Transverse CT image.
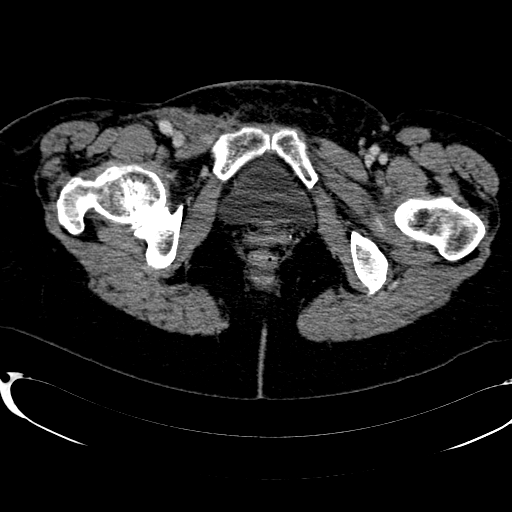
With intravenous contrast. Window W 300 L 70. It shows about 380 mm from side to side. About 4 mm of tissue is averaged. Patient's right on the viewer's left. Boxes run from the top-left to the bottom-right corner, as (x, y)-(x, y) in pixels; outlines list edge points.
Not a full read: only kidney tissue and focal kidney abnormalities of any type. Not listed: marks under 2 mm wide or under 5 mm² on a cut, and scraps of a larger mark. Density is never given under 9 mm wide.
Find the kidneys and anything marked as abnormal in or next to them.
No kidney is on this slice, which lies roughly 16 cm below the level of the kidneys.